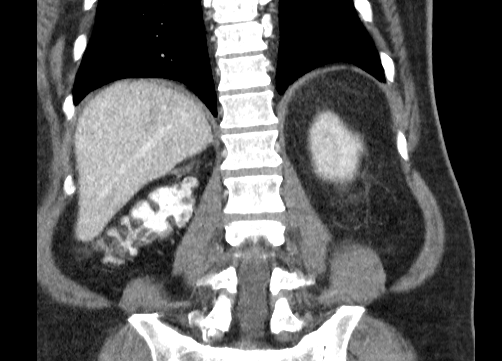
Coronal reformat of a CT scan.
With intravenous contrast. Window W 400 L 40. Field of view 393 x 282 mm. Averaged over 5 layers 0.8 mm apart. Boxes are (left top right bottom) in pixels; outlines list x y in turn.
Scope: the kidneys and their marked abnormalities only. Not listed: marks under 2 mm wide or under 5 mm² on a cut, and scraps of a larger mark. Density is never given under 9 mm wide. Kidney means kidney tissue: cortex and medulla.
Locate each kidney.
The right kidney is not seen on this cut. Left kidney tissue: outline (326 113 336 116 345 125 345 127 356 136 356 138 361 144 361 151 359 153 359 156 356 158 356 167 351 176 346 176 344 178 329 178 317 171 315 158 313 156 312 151 311 130 317 119 321 115).
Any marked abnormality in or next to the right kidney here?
No.
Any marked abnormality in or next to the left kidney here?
No. No focal abnormality is marked in the left kidney on this image.